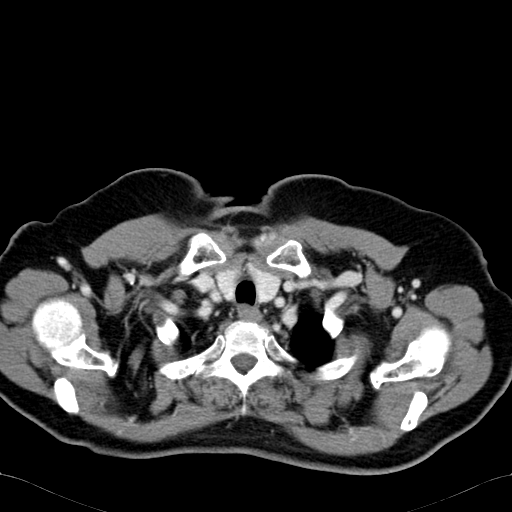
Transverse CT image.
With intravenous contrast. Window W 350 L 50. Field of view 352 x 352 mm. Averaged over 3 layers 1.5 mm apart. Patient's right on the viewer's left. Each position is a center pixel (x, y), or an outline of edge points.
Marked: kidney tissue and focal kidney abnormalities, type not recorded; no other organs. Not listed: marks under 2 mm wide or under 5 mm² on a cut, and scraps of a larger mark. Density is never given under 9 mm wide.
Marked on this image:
No kidney is on this slice, which lies roughly 25 cm above the level of the kidney.